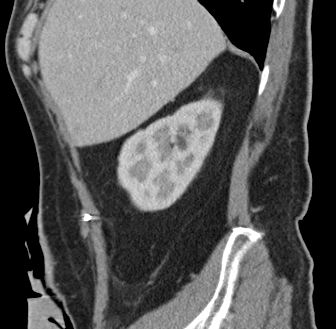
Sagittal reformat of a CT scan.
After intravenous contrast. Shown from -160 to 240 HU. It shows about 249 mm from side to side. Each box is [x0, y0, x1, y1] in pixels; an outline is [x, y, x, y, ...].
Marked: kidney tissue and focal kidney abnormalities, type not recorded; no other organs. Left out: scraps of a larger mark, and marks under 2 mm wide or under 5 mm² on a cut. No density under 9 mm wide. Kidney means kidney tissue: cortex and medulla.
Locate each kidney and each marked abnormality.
Right kidney tissue: [115, 94, 224, 213].
- 8 x 7 mm focal abnormality of the right kidney, posterior part, at [176, 139, 188, 151].